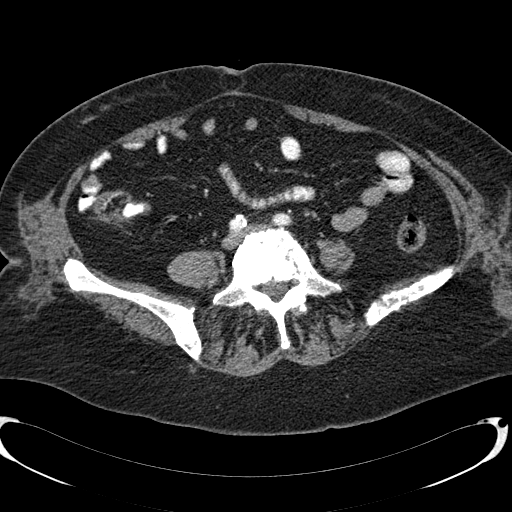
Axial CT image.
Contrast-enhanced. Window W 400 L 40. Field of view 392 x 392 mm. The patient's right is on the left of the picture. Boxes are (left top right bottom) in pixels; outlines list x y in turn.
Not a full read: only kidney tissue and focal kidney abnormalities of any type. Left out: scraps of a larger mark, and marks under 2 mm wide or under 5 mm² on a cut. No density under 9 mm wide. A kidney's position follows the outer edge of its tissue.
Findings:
No kidney is on this slice, which lies about 5 cm below the level of the kidneys.